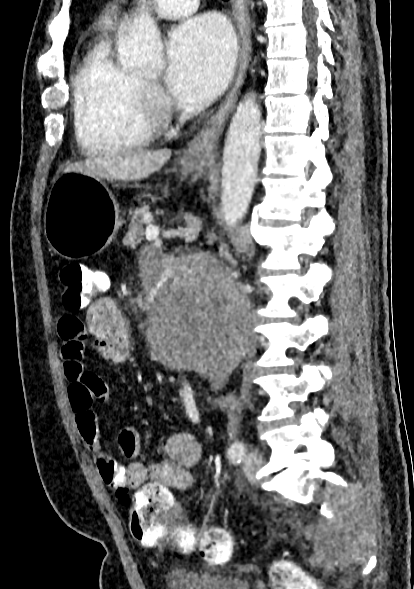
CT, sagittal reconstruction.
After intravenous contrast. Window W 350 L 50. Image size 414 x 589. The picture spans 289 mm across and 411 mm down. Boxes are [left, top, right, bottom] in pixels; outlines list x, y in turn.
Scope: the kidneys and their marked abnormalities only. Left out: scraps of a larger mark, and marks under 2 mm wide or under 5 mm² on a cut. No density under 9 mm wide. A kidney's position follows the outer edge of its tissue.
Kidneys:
No left kidney tissue is outlined on this cut, only the focal lesion.
The left kidney has a focal lesion of 108 by 80 mm, outline [144, 248, 158, 248, 166, 257, 178, 257, 193, 253, 205, 253, 214, 258, 221, 267, 231, 267, 233, 271, 239, 273, 239, 279, 234, 282, 234, 285, 252, 307, 252, 317, 250, 321, 252, 323, 251, 328, 254, 331, 251, 337, 253, 347, 237, 363, 237, 365, 233, 368, 228, 378, 203, 378, 193, 371, 179, 371, 173, 369, 169, 365, 161, 362, 152, 351, 150, 347, 148, 330, 146, 326, 146, 316, 144, 308, 142, 306, 141, 296, 143, 295, 140, 293, 140, 256, 141, 250]; average density 60 HU.